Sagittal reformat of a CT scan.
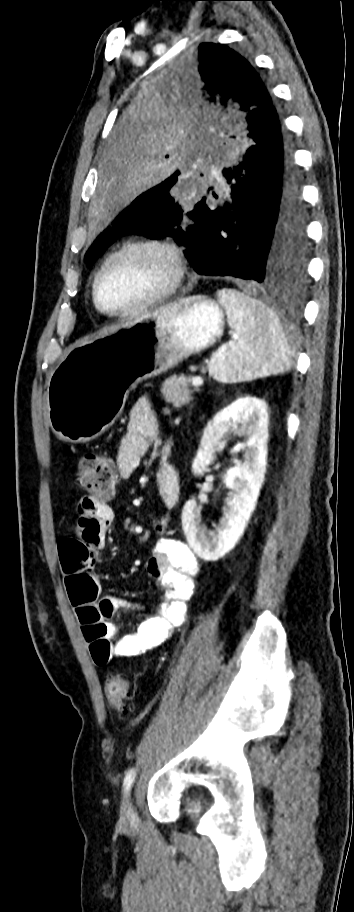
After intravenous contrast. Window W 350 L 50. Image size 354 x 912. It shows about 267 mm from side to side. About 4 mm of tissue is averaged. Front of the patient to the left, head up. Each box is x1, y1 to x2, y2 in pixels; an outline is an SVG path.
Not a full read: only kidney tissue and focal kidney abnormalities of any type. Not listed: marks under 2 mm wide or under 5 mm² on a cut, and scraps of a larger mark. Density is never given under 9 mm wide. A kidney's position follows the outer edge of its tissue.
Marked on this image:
The left renal parenchyma is at x1=180 y1=394 x2=270 y2=564.
No focal abnormality is marked in the left kidney on this image.